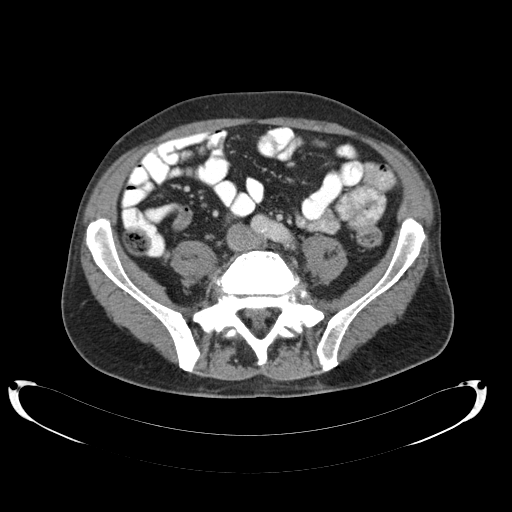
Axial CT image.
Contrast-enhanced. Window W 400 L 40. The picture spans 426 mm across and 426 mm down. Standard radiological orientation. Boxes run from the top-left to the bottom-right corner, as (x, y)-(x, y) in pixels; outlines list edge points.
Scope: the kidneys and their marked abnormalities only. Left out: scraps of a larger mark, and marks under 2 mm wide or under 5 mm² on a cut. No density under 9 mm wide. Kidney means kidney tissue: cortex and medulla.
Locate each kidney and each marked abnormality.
No kidney is on this slice, which lies about 4 cm below the level of the kidneys.